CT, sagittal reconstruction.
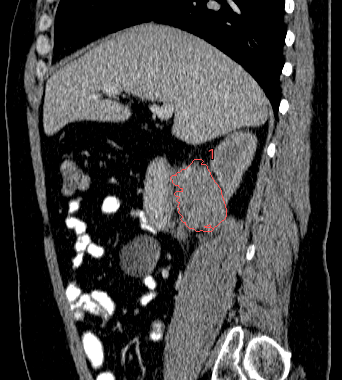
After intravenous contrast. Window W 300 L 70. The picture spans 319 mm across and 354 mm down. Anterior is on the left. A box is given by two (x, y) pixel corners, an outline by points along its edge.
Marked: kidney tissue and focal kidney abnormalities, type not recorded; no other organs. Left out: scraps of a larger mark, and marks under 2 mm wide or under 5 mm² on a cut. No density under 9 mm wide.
Right kidney tissue: in two parts, (201, 220)-(223, 234) and outline (235, 130) (244, 130) (246, 132) (251, 132) (256, 137) (257, 145) (249, 167) (242, 176) (239, 186) (229, 197) (224, 206) (220, 195) (220, 191) (217, 186) (221, 184) (219, 178) (213, 167) (213, 156) (216, 148) (222, 140) (233, 134).
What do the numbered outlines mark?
1. The right kidney has an abnormality of 66 x 41 mm, anterior part, mean about 70 HU, close to the kidney tissue beside it (about 65 HU).